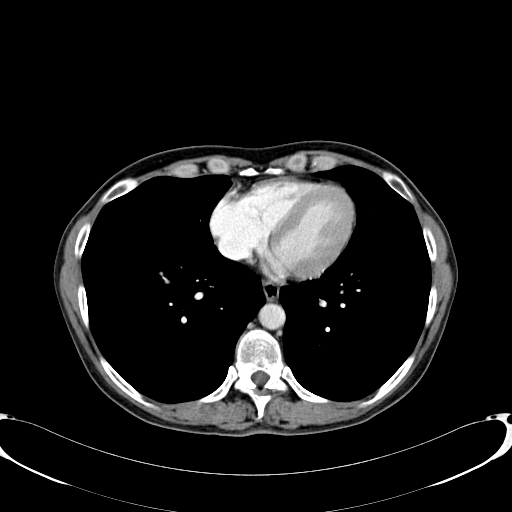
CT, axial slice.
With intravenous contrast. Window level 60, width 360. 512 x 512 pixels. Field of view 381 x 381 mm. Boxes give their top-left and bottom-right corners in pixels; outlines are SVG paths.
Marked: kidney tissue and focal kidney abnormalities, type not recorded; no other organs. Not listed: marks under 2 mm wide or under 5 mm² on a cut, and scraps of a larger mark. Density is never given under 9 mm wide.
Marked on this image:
The slice lies above the level of the kidneys, by about 8 cm; no kidney tissue is cut.